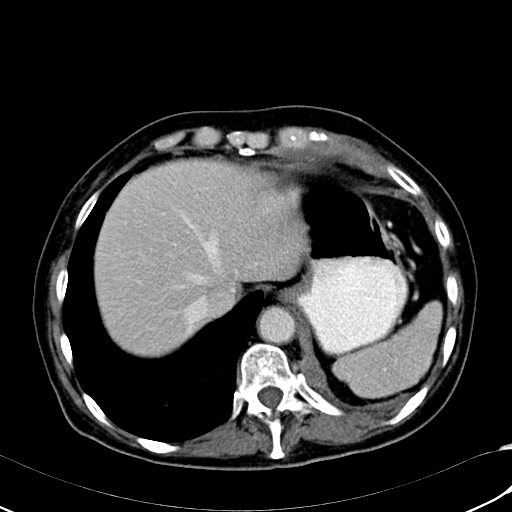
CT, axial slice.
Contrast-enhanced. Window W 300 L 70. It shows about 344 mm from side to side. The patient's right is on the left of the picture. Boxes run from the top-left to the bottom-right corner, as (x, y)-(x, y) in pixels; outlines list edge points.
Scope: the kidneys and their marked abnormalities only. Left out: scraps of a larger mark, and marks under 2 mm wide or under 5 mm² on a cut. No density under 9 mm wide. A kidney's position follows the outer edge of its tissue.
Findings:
The slice lies above the level of the kidneys, by roughly 3 cm; no kidney tissue is cut.